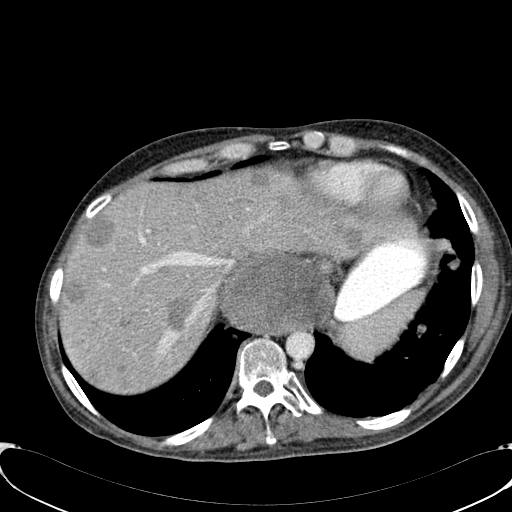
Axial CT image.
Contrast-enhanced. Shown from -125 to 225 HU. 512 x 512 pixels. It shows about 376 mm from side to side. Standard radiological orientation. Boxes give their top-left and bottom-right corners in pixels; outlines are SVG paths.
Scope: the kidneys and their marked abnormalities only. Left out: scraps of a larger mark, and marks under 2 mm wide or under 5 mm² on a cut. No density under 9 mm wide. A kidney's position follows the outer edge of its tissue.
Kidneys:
No kidney is on this slice, which lies about 6 cm above the level of the kidneys.